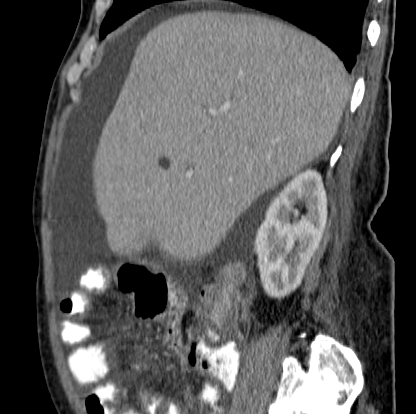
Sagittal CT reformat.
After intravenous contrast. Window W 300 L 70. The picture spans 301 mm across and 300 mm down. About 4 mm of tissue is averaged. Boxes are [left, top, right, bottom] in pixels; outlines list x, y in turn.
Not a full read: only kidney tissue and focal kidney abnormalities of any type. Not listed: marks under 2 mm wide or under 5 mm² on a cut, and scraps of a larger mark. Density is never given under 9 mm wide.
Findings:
The right renal parenchyma is at [253, 167, 329, 301].
The right kidney shows no marked lesion here.